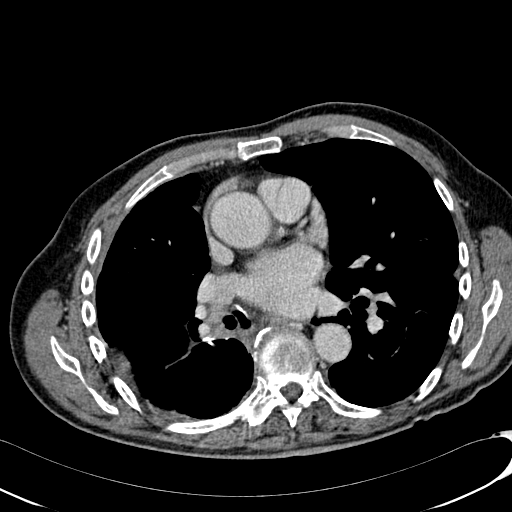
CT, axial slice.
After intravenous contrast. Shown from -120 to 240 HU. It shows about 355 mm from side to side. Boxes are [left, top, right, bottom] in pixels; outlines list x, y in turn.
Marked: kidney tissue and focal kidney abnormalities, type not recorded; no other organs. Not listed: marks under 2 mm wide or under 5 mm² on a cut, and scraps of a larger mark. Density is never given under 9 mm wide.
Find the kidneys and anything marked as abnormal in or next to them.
The slice lies above the level of the kidneys, by about 12 cm; no kidney tissue is cut.